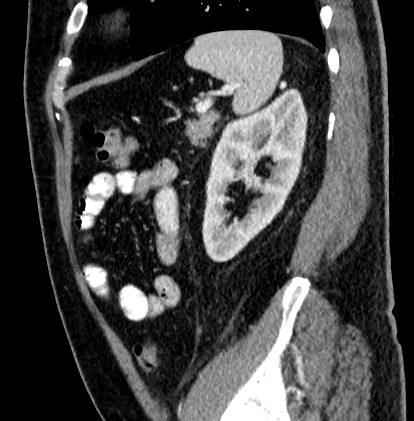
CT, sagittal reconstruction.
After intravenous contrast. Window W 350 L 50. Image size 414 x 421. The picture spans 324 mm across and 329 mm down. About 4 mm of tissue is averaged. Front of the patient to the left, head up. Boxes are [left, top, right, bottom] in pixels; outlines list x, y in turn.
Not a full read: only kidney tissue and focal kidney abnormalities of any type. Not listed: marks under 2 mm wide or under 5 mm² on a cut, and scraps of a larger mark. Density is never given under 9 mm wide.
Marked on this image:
Left kidney tissue: [201, 88, 309, 264].
No lesion is recorded in the left kidney on this cut.